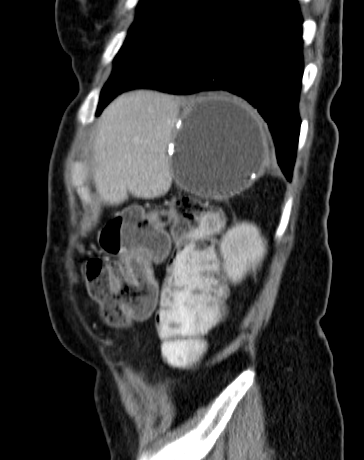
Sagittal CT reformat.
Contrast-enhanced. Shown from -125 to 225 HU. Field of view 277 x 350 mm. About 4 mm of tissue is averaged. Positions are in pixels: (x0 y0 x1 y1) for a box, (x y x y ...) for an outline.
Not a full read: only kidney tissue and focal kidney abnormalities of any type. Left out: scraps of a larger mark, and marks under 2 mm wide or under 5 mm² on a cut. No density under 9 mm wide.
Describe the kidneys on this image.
Right kidney tissue: (219 221 267 283).
No focal abnormality is marked in the right kidney on this image.